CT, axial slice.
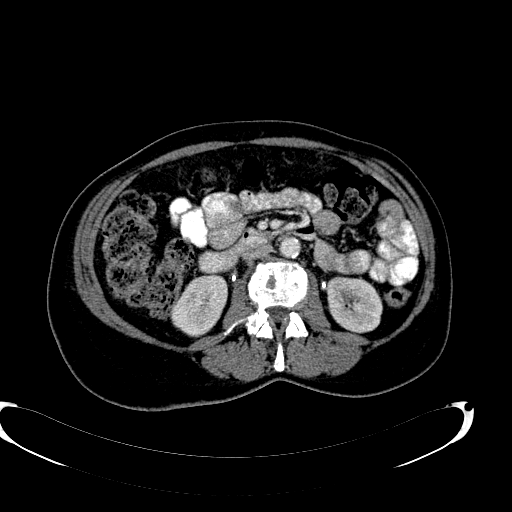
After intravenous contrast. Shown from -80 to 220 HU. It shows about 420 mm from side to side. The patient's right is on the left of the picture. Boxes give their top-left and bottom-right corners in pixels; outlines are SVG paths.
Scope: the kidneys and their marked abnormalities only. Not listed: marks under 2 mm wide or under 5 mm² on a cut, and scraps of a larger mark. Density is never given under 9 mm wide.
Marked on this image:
Right kidney x1=171 y1=273 x2=230 y2=338, cut through its lower pole. Left kidney tissue: x1=325 y1=276 x2=385 y2=335, at the level of its lower pole.
No abnormality is recorded in either kidney on this cut.